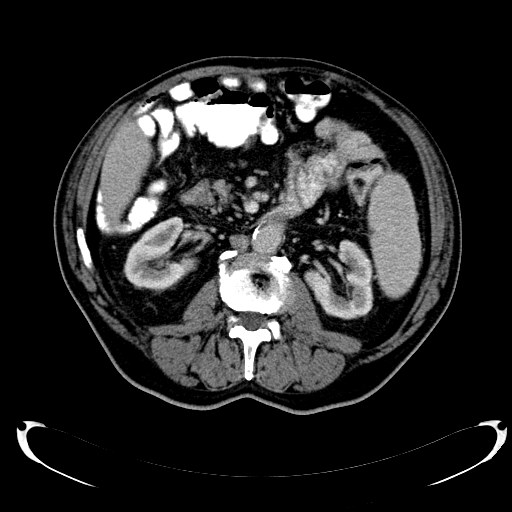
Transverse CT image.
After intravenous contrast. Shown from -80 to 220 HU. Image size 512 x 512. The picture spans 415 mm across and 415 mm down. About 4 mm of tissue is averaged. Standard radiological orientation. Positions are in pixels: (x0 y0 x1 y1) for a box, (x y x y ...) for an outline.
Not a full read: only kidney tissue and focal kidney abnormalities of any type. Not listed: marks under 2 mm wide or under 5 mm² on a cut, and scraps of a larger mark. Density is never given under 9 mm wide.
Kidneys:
Right kidney tissue: outline (171 218 181 218 183 220 182 233 178 237 173 246 169 248 166 254 163 254 151 260 149 263 153 267 161 269 175 261 191 258 192 266 190 270 182 280 169 288 155 289 148 287 139 287 133 284 126 276 125 264 134 244 146 231 155 225), at the level of its mid portion. Left kidney tissue: outline (343 241 353 242 357 244 361 249 363 249 371 264 371 290 373 291 373 306 371 307 369 313 367 313 365 316 351 318 350 320 328 315 323 310 321 304 316 300 315 295 313 294 310 286 307 284 305 279 305 274 308 270 321 271 321 273 324 276 328 276 331 280 332 289 338 295 347 299 348 294 349 295 352 291 352 288 347 285 347 281 345 280 345 275 348 272 349 267 339 259 339 244), cut through its mid portion.
No focal abnormality is marked in either kidney on this image.